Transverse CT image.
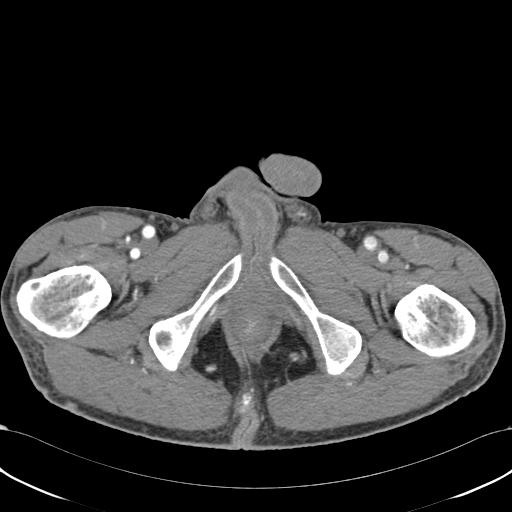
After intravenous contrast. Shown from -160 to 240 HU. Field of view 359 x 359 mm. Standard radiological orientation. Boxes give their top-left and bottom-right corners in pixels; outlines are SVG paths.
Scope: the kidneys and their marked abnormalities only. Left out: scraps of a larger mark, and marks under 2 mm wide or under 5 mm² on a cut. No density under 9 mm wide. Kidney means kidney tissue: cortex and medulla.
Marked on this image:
No kidney is on this slice, which lies about 20 cm below the level of the kidney.